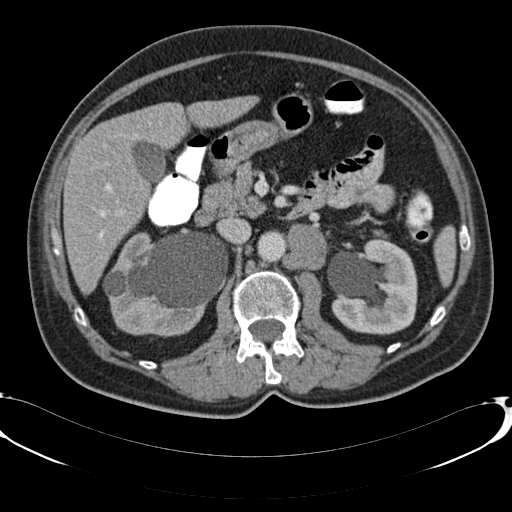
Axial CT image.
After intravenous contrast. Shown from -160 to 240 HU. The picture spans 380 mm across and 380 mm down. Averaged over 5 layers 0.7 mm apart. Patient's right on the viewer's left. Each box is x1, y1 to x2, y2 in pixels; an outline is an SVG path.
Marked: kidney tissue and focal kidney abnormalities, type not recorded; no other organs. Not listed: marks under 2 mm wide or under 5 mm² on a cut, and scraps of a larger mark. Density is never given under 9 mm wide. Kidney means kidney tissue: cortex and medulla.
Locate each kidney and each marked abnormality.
Right kidney tissue: outline M139 233L147 234L150 237L152 249L151 251L143 254L132 264L129 271L130 288L135 294L147 299L150 302L159 303L163 306H166L174 310H179L182 308L194 307L199 305L203 306V313L197 323L190 330L184 333L177 335H134L124 331L116 324L114 320L111 311L110 300L108 299V296L117 297L121 295L126 291L127 286L126 277L124 274L118 270L115 272L112 271L116 266L124 245L130 238Z; the slice crosses its mid portion. Left kidney tissue: outline M373 240L389 241L390 243L396 245L397 247L403 249L410 256L412 263L414 264L416 279L418 280V305L416 306L414 321L406 329L397 331L396 333L392 334L362 333L361 331L349 329L339 319L335 317L333 310L331 309L334 300L339 298L340 296H345L346 298L350 299L364 300L367 305L372 307H380L384 304L385 299L387 298V295L384 291L381 290L380 286L381 284L384 286L387 282V279L385 278L384 274L385 266L382 263H377L376 261L369 260L365 253V245L369 241Z, at the level of its mid portion.
- Focal lesion of the right kidney, anterolateral part, 21 mm, at x1=102 y1=269 x2=128 y2=298; about 5 HU inside, close to water in density, lower than the kidney tissue beside it (about 70 HU).
No focal abnormality is marked in the left kidney on this image.